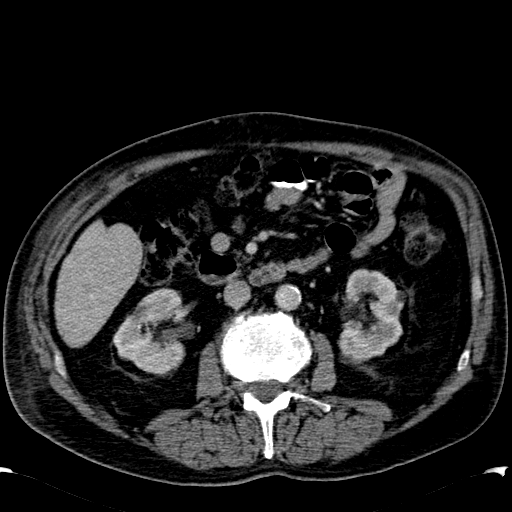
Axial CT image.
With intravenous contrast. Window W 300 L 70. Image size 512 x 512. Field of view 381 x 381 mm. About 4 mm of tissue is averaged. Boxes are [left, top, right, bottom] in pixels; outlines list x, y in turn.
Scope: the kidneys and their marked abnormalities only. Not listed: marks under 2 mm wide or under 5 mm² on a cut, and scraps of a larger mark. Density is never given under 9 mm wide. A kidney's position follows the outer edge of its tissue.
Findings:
Right kidney tissue: outline [161, 289, 172, 289, 178, 292, 182, 299, 182, 306, 178, 314, 175, 316, 162, 318, 162, 320, 157, 324, 154, 328, 154, 340, 158, 343, 167, 343, 171, 340, 179, 341, 184, 348, 185, 356, 181, 365, 176, 369, 172, 370, 168, 374, 156, 375, 141, 371, 131, 361, 127, 361, 122, 358, 113, 342, 113, 337, 119, 326, 129, 317, 132, 316, 134, 319, 137, 319, 142, 315, 144, 309, 141, 305, 138, 304, 145, 296], cut through its interpolar region. Left kidney [337, 267, 407, 363].
Right renal focal lesion, at [131, 304, 145, 320]; seen only at its margin on this cut. The left kidney has a focal lesion of 8 by 8 mm, anterolateral part, at [394, 290, 407, 303].